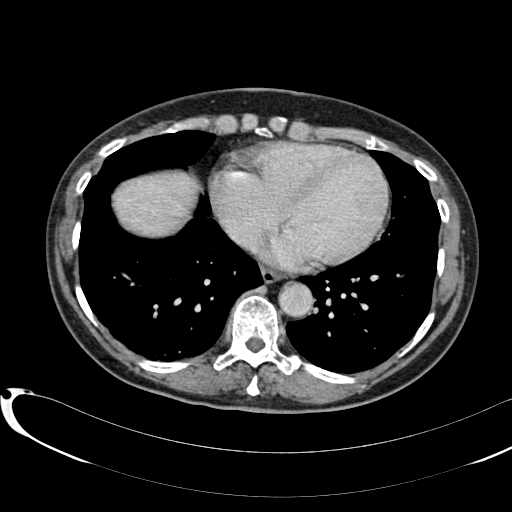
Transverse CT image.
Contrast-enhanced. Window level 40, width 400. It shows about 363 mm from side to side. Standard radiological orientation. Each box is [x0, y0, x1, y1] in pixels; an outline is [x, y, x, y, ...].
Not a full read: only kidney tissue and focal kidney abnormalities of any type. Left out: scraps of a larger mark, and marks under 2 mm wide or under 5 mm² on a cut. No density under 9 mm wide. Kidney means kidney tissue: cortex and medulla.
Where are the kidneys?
This slice is roughly 8 cm above the level of the kidneys and shows no kidney.
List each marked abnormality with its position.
None.